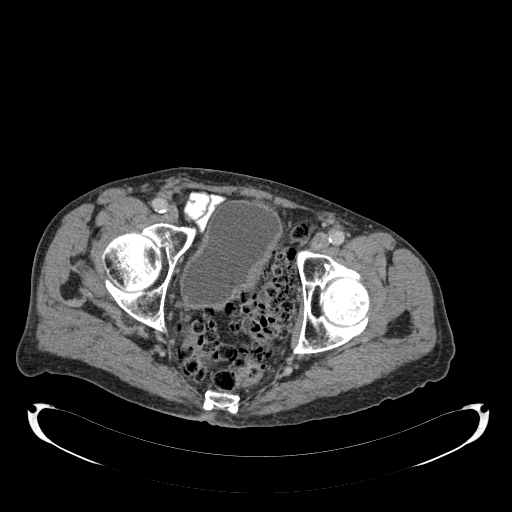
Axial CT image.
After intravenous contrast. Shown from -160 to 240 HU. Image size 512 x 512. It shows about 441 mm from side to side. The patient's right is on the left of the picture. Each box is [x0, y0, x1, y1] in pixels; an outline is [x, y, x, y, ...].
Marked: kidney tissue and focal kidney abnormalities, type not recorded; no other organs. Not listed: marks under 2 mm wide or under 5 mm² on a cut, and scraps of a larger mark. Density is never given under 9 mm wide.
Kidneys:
The slice lies below the level of the kidneys, by roughly 12 cm; no kidney tissue is cut.